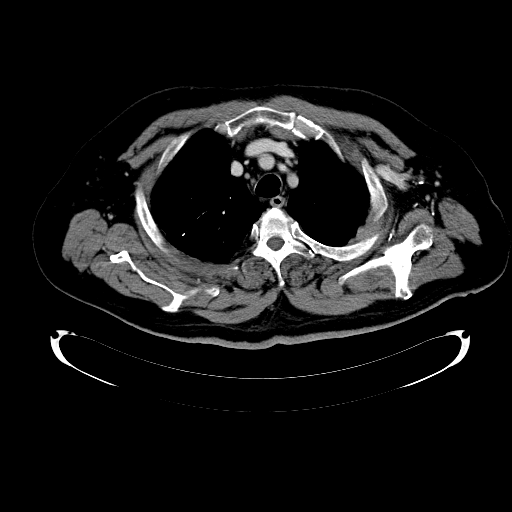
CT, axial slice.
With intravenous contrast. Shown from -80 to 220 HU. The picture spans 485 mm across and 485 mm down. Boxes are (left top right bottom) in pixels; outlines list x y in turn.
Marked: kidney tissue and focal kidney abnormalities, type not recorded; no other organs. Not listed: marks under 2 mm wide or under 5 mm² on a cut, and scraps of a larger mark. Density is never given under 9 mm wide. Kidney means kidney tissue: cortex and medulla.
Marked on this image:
No kidney is on this slice, which lies about 23 cm above the level of the kidneys.